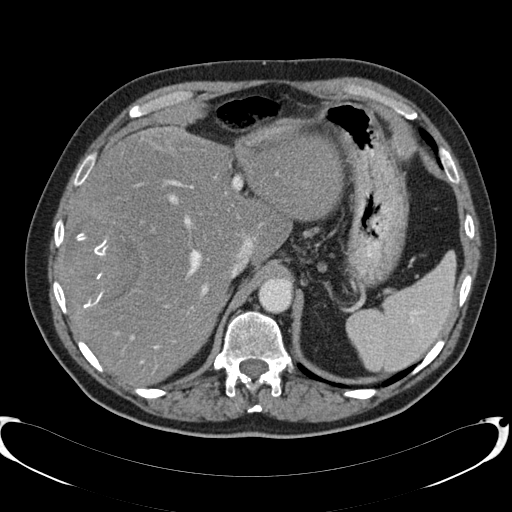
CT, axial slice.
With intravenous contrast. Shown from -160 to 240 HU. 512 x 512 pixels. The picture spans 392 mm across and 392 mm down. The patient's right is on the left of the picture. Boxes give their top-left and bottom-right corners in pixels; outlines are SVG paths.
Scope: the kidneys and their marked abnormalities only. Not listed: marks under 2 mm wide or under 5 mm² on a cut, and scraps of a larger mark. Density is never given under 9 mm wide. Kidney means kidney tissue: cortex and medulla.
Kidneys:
No kidney is on this slice, which lies less than 3 cm above the level of the kidneys.